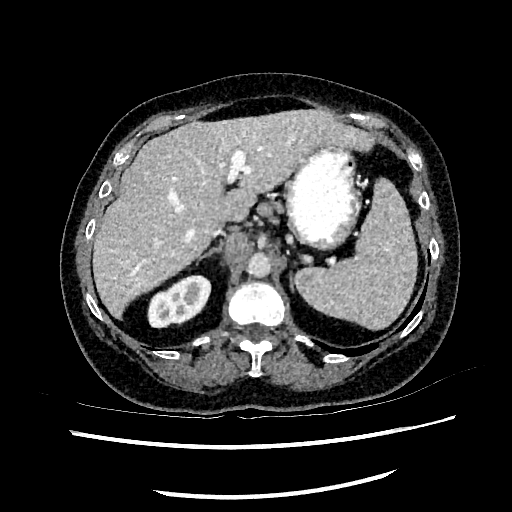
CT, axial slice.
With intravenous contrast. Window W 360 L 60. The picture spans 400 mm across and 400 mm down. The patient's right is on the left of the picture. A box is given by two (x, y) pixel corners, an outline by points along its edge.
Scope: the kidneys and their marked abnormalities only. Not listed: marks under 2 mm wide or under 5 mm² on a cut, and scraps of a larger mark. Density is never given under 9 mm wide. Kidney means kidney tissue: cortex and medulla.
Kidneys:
The right renal parenchyma is at (148, 275)-(213, 330); the slice crosses its upper third. No left kidney on this image.
No lesion is recorded in the right kidney on this cut.